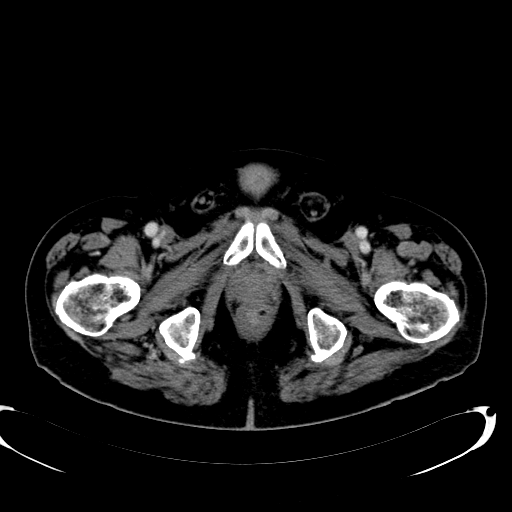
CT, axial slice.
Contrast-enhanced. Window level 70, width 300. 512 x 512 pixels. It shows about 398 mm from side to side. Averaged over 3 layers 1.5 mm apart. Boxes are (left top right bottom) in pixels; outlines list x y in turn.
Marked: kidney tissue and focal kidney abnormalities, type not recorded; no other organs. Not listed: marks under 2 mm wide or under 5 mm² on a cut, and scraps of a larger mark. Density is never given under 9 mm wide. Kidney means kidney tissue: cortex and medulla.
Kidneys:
No kidney is on this slice, which lies about 22 cm below the level of the kidneys.